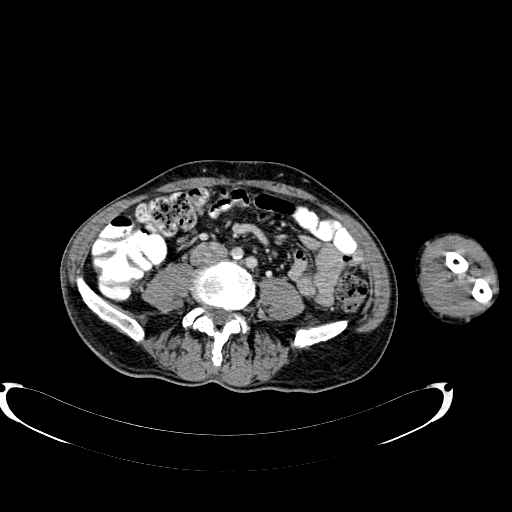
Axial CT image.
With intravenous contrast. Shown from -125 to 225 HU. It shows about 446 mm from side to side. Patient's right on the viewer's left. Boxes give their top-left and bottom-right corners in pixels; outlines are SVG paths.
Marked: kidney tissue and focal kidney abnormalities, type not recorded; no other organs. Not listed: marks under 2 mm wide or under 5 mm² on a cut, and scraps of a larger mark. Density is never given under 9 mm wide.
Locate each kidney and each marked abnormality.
This slice is less than 3 cm below the level of the kidneys and shows no kidney.